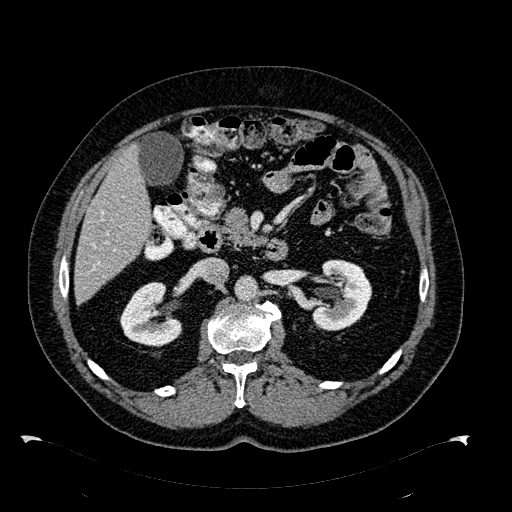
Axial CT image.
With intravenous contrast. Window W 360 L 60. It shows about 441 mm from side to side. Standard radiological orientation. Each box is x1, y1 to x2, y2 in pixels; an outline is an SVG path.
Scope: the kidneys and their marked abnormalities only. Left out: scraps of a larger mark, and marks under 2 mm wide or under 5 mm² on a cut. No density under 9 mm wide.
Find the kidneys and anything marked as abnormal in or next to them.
The right renal parenchyma is at x1=119 y1=280 x2=183 y2=348; the slice crosses its interpolar region. The left renal parenchyma is at x1=311 y1=258 x2=374 y2=332, cut through its interpolar region.
No focal lesion is recorded in the right kidney on this cut.